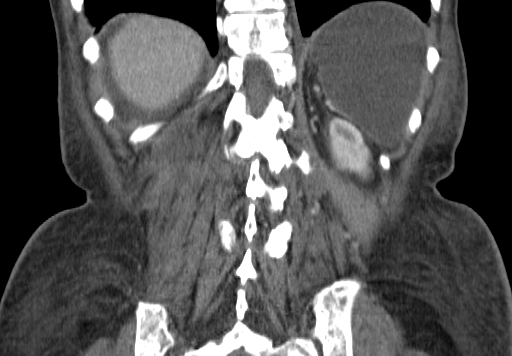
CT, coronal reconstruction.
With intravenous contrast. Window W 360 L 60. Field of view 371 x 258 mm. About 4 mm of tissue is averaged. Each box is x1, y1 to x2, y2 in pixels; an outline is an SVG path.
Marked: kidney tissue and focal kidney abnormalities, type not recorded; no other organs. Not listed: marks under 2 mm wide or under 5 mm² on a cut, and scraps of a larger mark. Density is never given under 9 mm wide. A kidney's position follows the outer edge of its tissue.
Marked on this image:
No right kidney on this image. The left renal parenchyma is at x1=326 y1=116 x2=372 y2=178.
No focal abnormality is marked in the left kidney on this image.